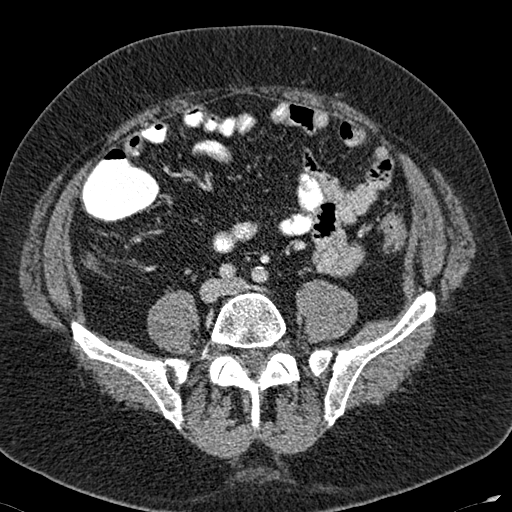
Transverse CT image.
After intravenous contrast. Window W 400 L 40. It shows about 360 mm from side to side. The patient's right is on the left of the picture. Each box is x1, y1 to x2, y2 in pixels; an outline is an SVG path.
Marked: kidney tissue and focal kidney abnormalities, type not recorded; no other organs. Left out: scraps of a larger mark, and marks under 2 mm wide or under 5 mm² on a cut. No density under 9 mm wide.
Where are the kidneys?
No kidney is on this slice, which lies roughly 5 cm below the level of the kidneys.
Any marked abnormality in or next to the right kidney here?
No.
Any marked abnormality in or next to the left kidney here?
No.